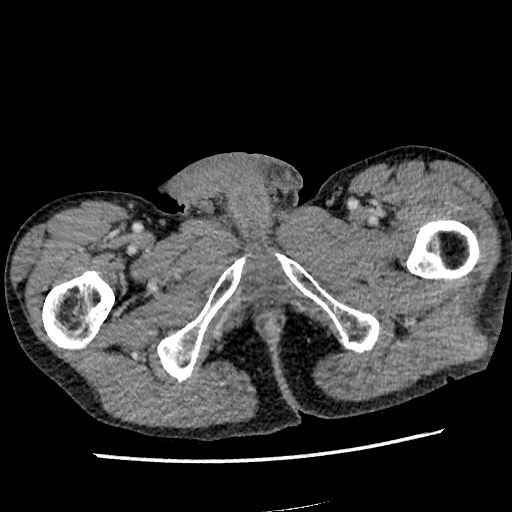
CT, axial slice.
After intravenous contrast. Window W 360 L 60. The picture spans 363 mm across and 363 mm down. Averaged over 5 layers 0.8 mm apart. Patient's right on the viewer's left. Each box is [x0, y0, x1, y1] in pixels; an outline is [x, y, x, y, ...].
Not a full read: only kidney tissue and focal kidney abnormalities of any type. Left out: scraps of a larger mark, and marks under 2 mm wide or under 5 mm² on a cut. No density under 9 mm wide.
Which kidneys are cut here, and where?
This slice is roughly 20 cm below the level of the kidneys and shows no kidney.
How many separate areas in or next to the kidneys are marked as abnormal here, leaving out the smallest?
None.